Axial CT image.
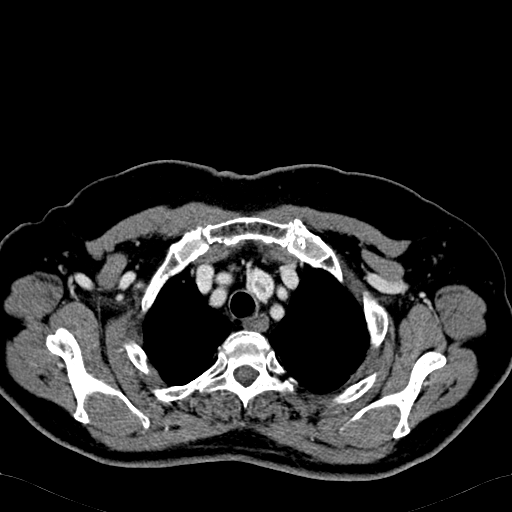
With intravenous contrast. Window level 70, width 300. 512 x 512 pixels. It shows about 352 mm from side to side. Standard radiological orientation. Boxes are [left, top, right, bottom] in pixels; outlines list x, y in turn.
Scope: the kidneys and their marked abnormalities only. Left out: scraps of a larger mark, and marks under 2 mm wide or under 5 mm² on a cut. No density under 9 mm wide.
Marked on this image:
This slice is about 23 cm above the level of the kidney and shows no kidney.